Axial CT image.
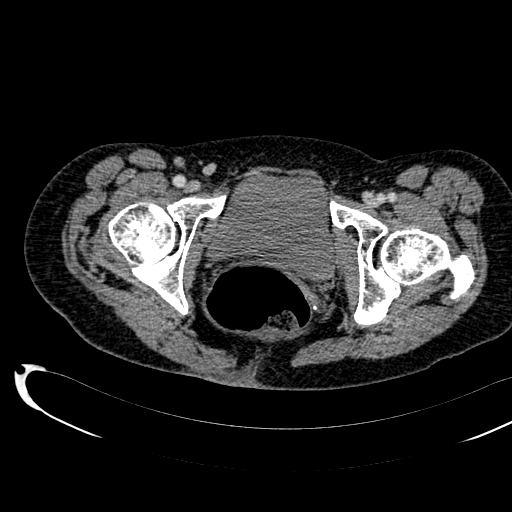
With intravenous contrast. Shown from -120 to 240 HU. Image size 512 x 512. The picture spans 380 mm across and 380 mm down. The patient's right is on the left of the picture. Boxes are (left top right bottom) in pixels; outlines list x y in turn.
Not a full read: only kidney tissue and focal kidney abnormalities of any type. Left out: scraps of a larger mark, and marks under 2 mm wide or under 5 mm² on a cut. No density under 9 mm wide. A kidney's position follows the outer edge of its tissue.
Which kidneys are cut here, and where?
The slice lies below the level of the kidneys, by roughly 21 cm; no kidney tissue is cut.
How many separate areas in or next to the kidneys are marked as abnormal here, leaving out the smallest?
None.